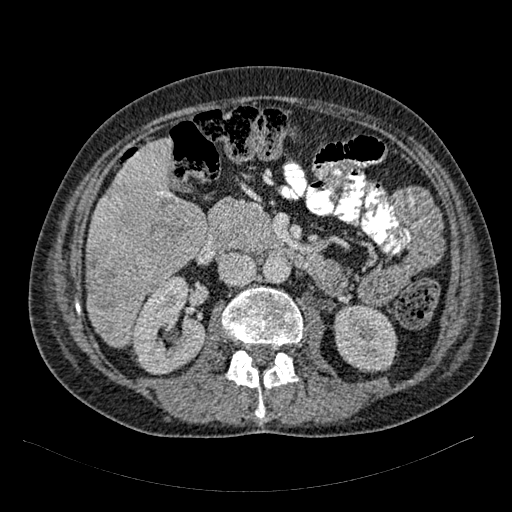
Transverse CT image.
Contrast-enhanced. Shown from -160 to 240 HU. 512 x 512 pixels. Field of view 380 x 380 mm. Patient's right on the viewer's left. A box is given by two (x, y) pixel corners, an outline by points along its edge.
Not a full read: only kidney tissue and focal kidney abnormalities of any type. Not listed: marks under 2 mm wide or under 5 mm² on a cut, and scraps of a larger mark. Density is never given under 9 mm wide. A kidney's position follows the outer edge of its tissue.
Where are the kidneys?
Right kidney tissue: outline (170, 277) (179, 277) (184, 281) (187, 285) (187, 297) (185, 297) (185, 304) (184, 303) (182, 305) (174, 318) (162, 327) (162, 331) (160, 334) (160, 345) (162, 347) (169, 349) (180, 340) (183, 337) (184, 323) (189, 320) (201, 324) (201, 327) (203, 327) (205, 330) (205, 340) (203, 346) (197, 354) (181, 367) (163, 375) (154, 375) (151, 372) (148, 372) (147, 370) (142, 368) (138, 363) (137, 352) (135, 349) (134, 331) (138, 324) (138, 318) (143, 308) (147, 305) (155, 291). Left kidney tissue: outline (354, 306) (373, 308) (380, 312) (385, 316) (397, 333) (396, 356) (391, 366) (385, 371) (355, 370) (340, 354) (336, 342) (335, 323) (336, 320) (338, 322) (338, 321) (338, 316) (341, 311) (344, 310) (346, 307); the slice crosses its lower pole.
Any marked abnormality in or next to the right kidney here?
No. The right kidney shows no marked focal abnormality here.
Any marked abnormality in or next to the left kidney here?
No. No focal abnormality is marked in the left kidney on this image.